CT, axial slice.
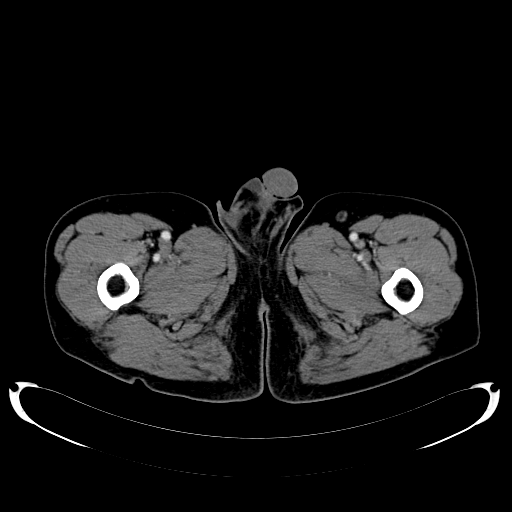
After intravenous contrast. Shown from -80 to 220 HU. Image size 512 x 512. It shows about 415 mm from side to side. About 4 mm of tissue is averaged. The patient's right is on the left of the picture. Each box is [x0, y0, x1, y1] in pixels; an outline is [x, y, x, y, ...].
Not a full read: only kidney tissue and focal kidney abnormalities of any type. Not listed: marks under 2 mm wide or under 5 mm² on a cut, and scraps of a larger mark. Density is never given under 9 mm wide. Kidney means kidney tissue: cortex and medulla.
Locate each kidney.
The slice lies below the level of the kidneys, by about 27 cm; no kidney tissue is cut.
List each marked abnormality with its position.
None.